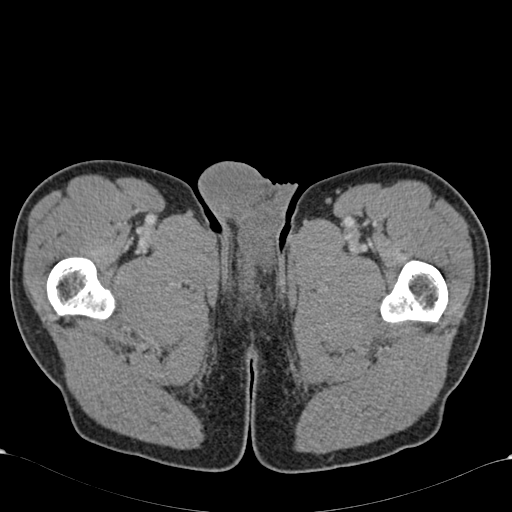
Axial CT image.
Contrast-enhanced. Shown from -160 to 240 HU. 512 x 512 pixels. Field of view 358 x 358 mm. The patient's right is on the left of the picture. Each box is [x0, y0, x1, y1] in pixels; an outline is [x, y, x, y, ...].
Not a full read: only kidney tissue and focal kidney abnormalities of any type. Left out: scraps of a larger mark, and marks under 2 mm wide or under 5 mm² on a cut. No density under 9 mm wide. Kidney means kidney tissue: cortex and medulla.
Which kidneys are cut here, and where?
No kidney is on this slice, which lies about 25 cm below the level of the kidney.
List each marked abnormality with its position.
None.